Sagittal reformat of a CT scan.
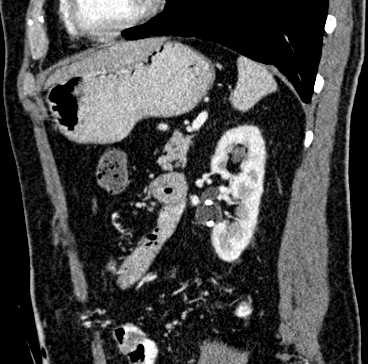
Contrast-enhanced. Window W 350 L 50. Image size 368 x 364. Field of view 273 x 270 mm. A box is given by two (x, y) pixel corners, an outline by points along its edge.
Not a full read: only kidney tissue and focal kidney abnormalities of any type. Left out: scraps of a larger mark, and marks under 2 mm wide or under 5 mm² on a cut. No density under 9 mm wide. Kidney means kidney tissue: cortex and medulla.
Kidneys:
The left renal parenchyma is at (209, 122)-(268, 264).
No focal abnormality is recorded in the left kidney on this cut.